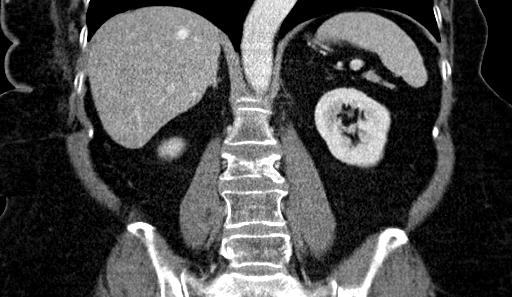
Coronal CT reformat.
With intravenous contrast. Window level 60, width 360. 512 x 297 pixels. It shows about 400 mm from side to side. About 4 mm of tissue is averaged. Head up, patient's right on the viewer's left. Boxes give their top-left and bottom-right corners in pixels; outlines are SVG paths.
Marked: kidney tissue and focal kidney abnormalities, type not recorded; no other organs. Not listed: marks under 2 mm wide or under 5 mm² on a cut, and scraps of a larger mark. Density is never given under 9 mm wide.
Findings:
Right kidney x1=160 y1=137 x2=184 y2=157. Left kidney x1=312 y1=86 x2=392 y2=168.
No abnormality is recorded in the right kidney on this cut.